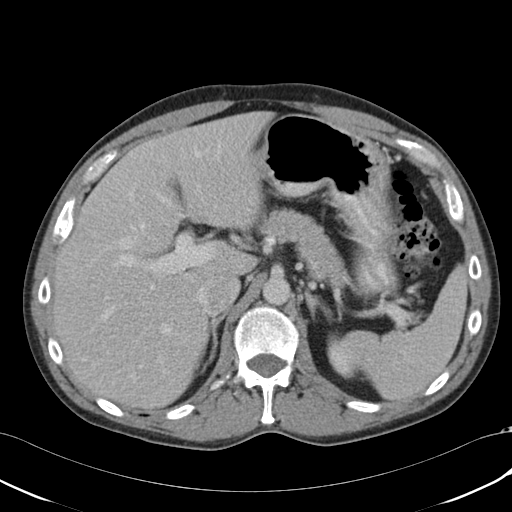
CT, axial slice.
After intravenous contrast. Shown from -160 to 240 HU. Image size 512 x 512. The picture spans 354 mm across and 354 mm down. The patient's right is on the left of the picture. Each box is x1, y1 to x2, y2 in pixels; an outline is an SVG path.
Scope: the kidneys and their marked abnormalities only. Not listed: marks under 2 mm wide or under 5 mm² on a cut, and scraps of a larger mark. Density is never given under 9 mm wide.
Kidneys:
No right kidney on this image. Left kidney tissue: outline M333 342H339L344 347L347 352L348 357L353 365V374L349 377H344L339 374L330 362L328 350L330 345Z, cut through its upper pole.
No focal abnormality is recorded in the left kidney on this cut.